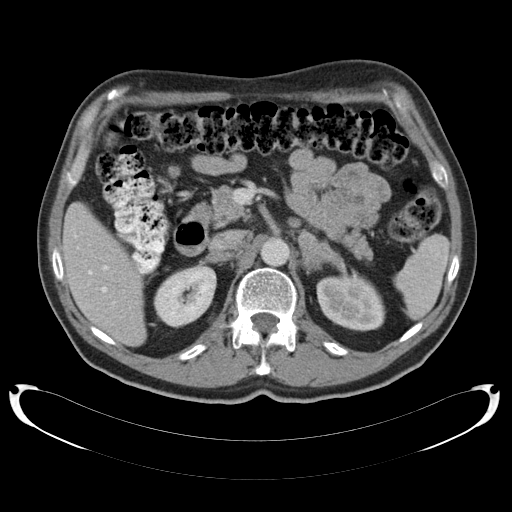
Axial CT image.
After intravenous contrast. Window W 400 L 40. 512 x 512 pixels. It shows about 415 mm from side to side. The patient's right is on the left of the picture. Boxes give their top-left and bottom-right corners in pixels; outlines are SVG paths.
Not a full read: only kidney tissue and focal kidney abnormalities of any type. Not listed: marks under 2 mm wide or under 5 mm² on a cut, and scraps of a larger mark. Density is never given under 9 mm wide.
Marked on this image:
Right kidney x1=154 y1=264 x2=219 y2=329, at the level of its upper third. The left renal parenchyma is at x1=315 y1=274 x2=386 y2=333, cut through its upper third.
No lesion is recorded in either kidney on this cut.